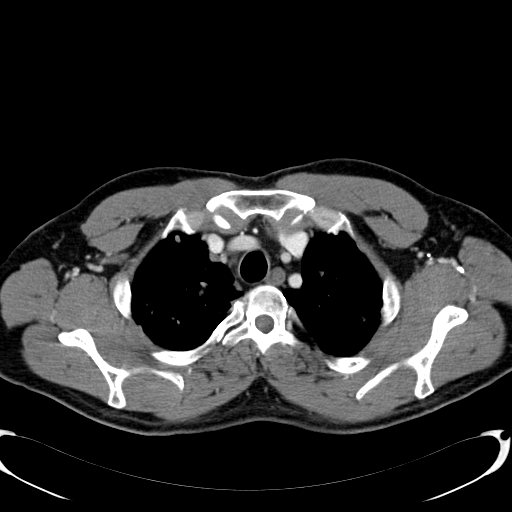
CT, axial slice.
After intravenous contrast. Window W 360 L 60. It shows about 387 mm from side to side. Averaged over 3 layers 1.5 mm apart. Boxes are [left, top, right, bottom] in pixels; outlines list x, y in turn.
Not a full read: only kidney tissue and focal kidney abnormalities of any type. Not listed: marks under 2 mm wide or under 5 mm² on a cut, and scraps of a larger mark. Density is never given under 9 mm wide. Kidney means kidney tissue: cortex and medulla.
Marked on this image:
The slice lies above the level of the kidney, by roughly 21 cm; no kidney tissue is cut.